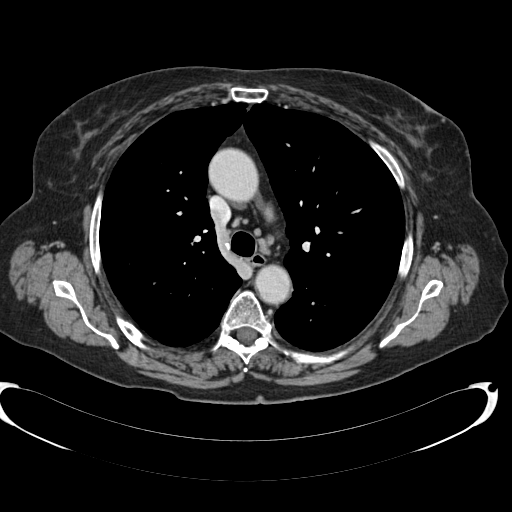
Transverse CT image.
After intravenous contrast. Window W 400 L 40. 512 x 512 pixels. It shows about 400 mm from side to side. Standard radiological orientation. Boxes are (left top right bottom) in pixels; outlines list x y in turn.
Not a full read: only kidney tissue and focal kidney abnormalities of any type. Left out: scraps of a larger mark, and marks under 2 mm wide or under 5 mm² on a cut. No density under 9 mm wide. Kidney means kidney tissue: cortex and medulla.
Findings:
The slice lies above the level of the kidneys, by roughly 20 cm; no kidney tissue is cut.